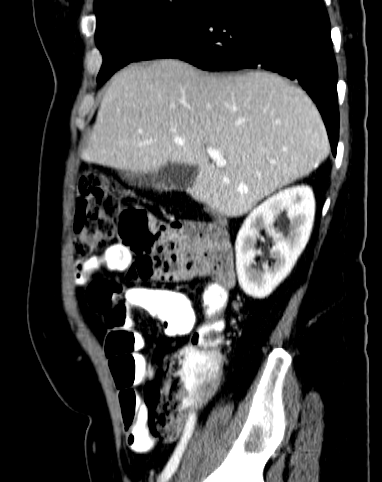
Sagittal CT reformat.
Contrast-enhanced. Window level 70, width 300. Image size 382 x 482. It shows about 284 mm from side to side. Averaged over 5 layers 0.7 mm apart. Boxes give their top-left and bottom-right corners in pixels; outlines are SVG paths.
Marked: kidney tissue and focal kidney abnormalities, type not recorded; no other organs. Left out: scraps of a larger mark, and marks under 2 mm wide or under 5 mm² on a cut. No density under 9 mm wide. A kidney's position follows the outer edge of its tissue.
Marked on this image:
The right renal parenchyma is at x1=233 y1=183 x2=317 y2=301.
The right kidney shows no marked focal lesion here.